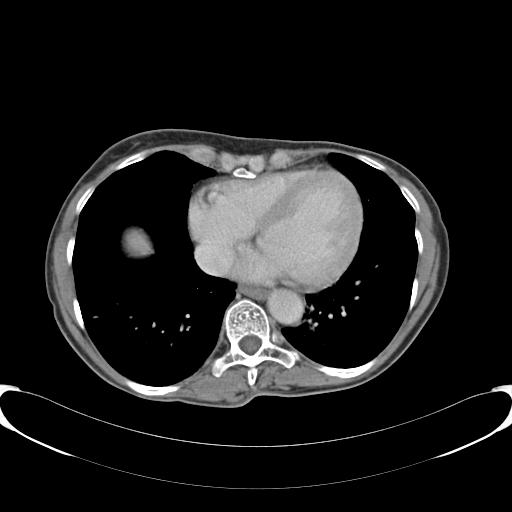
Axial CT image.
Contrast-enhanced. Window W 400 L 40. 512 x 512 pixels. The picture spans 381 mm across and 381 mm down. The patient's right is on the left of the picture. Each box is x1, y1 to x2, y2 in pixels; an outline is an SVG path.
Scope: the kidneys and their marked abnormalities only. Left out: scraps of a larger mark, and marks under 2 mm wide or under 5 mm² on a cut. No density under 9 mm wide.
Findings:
This slice is roughly 6 cm above the level of the kidneys and shows no kidney.